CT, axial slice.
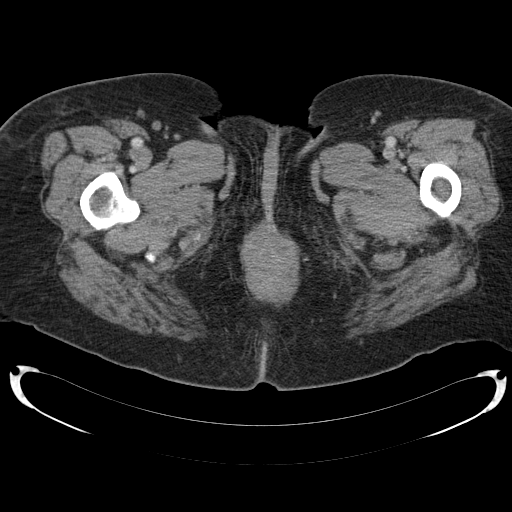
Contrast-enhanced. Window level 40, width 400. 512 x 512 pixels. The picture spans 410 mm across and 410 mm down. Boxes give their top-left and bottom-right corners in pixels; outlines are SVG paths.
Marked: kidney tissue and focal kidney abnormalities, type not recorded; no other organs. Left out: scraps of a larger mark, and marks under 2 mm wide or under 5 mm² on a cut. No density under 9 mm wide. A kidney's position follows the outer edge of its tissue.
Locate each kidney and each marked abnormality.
This slice is about 23 cm below the level of the kidney and shows no kidney.